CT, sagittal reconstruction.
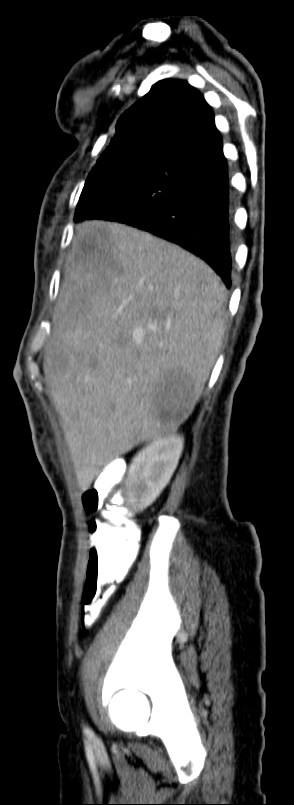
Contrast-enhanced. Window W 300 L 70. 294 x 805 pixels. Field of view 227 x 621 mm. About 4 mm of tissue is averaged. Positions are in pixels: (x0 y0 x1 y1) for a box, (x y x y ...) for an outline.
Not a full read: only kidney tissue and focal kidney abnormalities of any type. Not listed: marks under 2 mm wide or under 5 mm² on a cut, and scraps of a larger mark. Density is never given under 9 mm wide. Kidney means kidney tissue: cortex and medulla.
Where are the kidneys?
Right kidney tissue: (123 433 185 512).
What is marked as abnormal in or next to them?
No focal lesion is recorded in the right kidney on this cut.